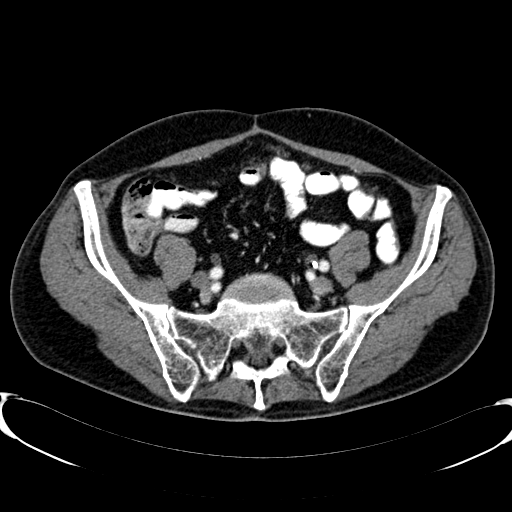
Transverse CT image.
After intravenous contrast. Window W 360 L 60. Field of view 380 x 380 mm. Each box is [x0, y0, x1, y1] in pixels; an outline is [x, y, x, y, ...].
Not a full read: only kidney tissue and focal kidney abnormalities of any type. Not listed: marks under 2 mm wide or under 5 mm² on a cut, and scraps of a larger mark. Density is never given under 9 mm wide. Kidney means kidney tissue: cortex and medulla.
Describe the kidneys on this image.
The slice lies below the level of the kidneys, by about 10 cm; no kidney tissue is cut.